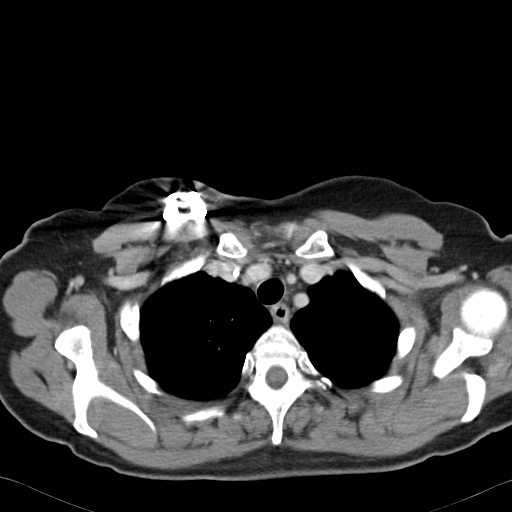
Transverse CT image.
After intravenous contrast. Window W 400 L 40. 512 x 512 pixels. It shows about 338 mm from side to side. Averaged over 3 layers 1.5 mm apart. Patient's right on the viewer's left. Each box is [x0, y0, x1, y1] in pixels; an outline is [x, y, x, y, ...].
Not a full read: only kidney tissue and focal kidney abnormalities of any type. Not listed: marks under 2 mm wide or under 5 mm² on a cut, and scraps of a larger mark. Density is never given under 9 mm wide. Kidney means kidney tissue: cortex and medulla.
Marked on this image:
The slice lies above the level of the kidneys, by roughly 20 cm; no kidney tissue is cut.